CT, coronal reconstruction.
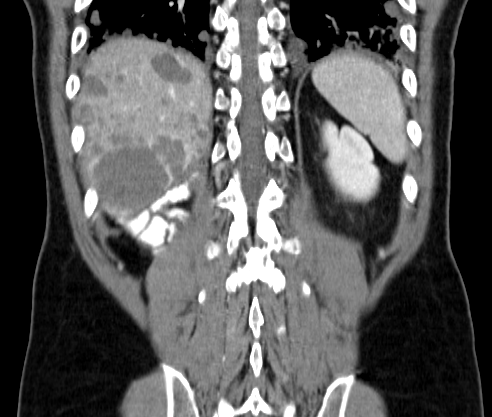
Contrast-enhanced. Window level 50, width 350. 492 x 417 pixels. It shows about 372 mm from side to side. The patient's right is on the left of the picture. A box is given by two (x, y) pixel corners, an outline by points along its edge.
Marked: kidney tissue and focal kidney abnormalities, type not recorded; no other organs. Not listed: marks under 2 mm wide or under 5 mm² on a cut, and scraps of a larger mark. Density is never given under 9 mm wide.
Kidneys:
No right kidney on this image. Left kidney tissue: outline (326, 121) (330, 121) (339, 129) (345, 126) (352, 127) (365, 139) (372, 150) (373, 162) (380, 174) (380, 183) (376, 192) (368, 200) (355, 200) (341, 194) (337, 190) (335, 184) (332, 182) (331, 176) (327, 169) (328, 152) (324, 147) (323, 143) (323, 127).
The left kidney shows no marked focal lesion here.